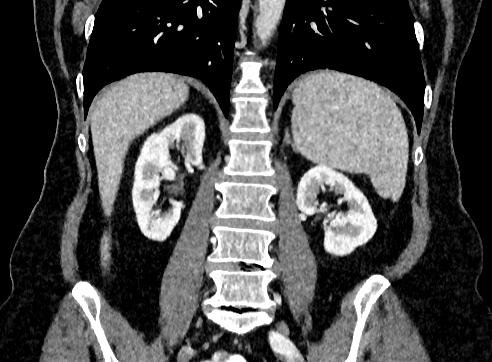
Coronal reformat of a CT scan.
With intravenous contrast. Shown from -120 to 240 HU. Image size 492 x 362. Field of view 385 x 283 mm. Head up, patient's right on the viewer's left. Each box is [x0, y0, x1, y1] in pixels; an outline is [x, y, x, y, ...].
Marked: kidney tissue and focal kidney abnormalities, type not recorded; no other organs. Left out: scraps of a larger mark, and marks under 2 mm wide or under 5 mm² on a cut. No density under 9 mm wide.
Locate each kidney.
Right kidney [130, 113, 207, 243]. Left kidney tissue: [295, 163, 379, 257].
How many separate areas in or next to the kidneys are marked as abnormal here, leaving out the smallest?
None.
No focal abnormality is marked in either kidney on this image.